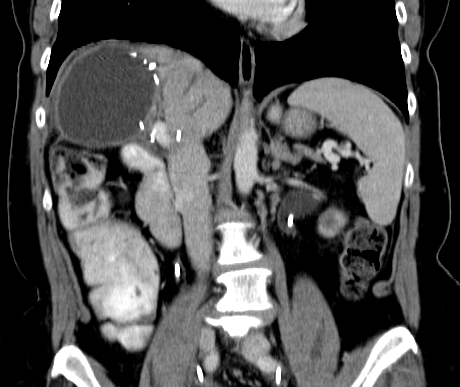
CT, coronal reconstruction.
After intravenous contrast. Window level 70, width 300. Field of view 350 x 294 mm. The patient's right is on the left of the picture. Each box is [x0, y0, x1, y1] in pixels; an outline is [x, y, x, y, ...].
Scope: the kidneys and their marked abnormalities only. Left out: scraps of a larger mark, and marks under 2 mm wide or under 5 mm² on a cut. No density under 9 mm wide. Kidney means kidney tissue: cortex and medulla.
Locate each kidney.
The right kidney is not seen on this cut. Left kidney tissue: [316, 206, 349, 241].
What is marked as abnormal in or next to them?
No focal abnormality is marked in the left kidney on this image.